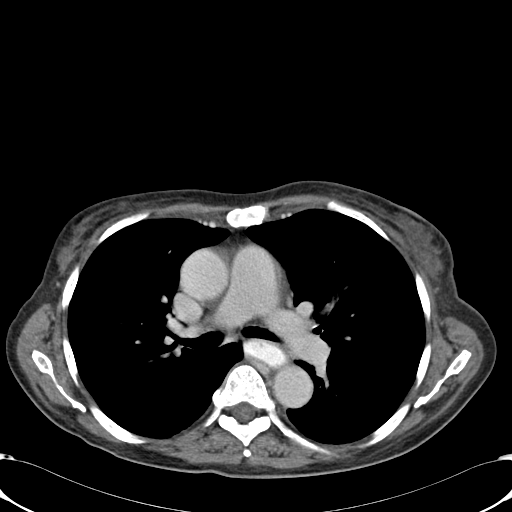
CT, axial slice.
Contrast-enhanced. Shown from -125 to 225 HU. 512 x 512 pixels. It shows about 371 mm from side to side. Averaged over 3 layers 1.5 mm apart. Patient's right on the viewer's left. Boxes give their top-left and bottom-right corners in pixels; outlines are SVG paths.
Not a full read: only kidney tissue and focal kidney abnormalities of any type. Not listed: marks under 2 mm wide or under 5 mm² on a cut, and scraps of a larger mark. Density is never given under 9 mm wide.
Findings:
No kidney is on this slice, which lies roughly 19 cm above the level of the kidneys.